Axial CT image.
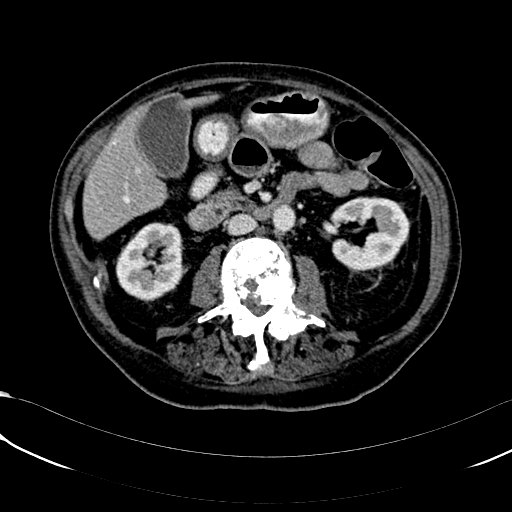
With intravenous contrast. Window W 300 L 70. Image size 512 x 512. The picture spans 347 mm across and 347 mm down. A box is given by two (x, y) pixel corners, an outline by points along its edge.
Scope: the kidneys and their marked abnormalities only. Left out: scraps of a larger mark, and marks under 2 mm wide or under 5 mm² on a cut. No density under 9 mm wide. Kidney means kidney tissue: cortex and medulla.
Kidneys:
Right kidney tissue: outline (152, 223) (162, 223) (167, 224) (168, 226) (173, 226) (179, 232) (181, 238) (181, 245) (183, 246) (183, 249) (181, 250) (181, 268) (183, 269) (183, 276) (181, 277) (180, 282) (177, 284) (176, 288) (173, 291) (168, 292) (167, 294) (157, 298) (156, 300) (146, 301) (128, 294) (122, 288) (120, 280) (118, 279) (117, 266) (118, 258) (120, 257) (121, 252) (124, 250) (125, 246) (143, 227); the slice crosses its lower third. Left kidney tissue: outline (359, 198) (390, 199) (391, 201) (400, 205) (401, 209) (406, 214) (407, 219) (409, 220) (409, 235) (407, 236) (406, 242) (400, 247) (397, 255) (392, 259) (390, 263) (386, 264) (385, 266) (377, 267) (376, 269) (350, 269) (340, 261) (336, 260) (332, 252) (332, 243) (338, 241) (339, 239) (351, 243) (352, 245) (356, 245) (360, 248) (362, 248) (366, 244) (367, 236) (378, 231) (378, 227) (376, 226) (374, 218) (339, 219) (338, 219) (341, 221) (331, 221) (331, 215) (341, 205) (343, 205) (345, 202) (349, 202) (353, 199).
No focal lesion is recorded in either kidney on this cut.